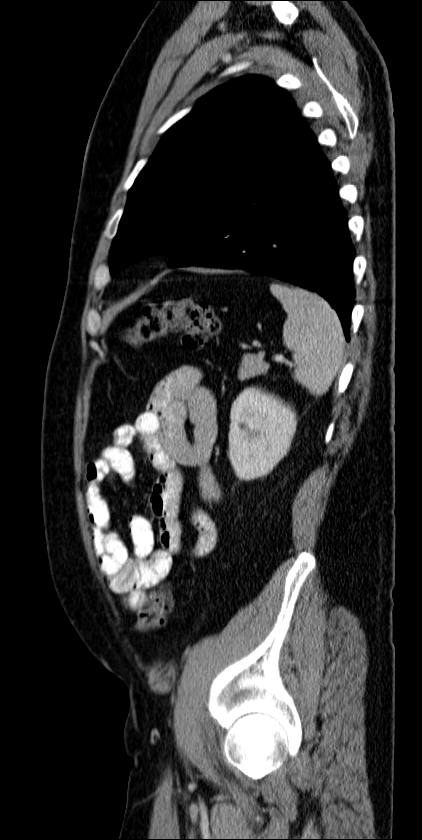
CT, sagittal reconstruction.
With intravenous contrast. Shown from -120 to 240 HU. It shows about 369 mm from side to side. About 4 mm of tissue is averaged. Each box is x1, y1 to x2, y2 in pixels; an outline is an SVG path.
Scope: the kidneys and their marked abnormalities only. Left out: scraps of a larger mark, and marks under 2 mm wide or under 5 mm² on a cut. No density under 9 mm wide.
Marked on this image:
Left kidney tissue: outline M253 389H260L267 396H271L286 406L294 409V432L286 454L273 468L256 478H241L236 474L229 450L231 409L238 397L242 393Z.
The left kidney has a lesion of 8 mm, anterior part, at x1=237 y1=421 x2=248 y2=431.